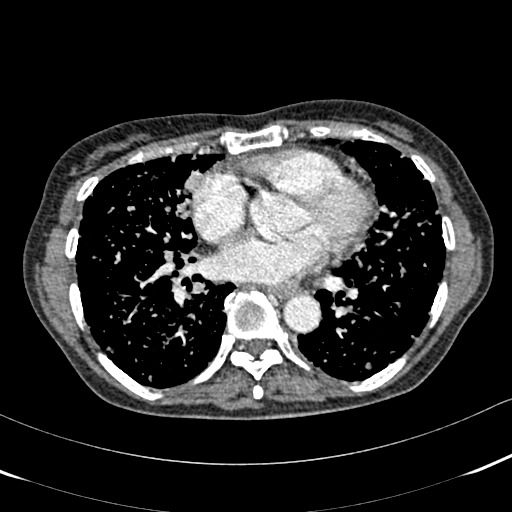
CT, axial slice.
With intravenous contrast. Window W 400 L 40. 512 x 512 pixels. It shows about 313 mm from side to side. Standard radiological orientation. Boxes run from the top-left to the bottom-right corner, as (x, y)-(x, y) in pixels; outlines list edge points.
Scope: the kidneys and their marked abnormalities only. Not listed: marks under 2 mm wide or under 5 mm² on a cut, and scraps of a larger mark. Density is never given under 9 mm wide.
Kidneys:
The slice lies above the level of the kidneys, by about 8 cm; no kidney tissue is cut.